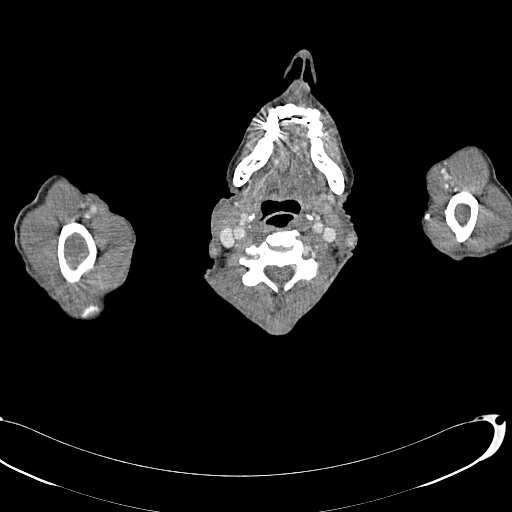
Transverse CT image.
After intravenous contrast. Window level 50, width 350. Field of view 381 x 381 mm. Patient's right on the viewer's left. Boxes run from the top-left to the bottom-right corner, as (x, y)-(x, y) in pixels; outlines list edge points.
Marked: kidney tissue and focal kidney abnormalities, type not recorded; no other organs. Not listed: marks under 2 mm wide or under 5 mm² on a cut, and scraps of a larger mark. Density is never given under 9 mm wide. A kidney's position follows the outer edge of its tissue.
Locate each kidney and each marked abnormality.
This slice is roughly 38 cm above the level of the kidney and shows no kidney.